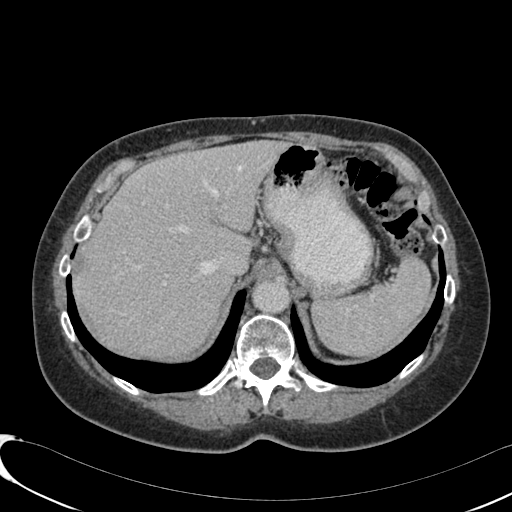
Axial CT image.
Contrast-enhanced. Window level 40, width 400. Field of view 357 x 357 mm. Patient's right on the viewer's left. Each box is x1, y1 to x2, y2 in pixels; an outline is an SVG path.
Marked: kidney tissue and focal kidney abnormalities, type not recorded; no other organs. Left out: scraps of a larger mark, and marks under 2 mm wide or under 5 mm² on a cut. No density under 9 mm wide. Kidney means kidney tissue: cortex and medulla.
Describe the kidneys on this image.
The slice lies above the level of the kidneys, by less than 3 cm; no kidney tissue is cut.